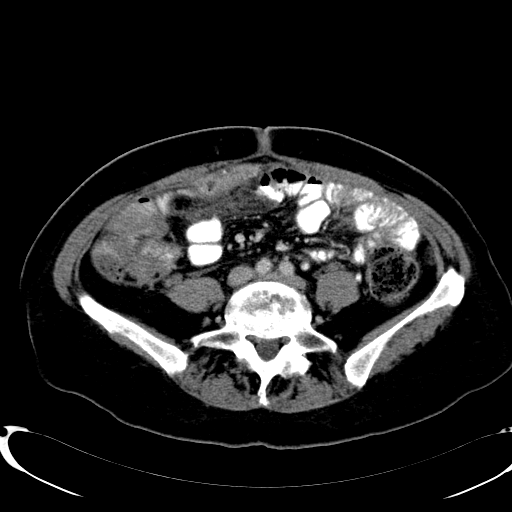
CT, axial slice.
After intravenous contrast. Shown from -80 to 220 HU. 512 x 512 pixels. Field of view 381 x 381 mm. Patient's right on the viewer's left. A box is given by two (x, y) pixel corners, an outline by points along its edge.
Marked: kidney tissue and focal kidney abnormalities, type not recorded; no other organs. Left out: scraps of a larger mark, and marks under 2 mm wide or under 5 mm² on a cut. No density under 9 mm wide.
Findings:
This slice is about 3 cm below the level of the kidneys and shows no kidney.